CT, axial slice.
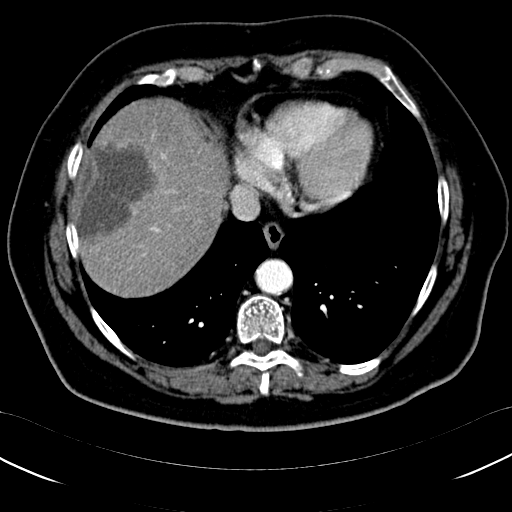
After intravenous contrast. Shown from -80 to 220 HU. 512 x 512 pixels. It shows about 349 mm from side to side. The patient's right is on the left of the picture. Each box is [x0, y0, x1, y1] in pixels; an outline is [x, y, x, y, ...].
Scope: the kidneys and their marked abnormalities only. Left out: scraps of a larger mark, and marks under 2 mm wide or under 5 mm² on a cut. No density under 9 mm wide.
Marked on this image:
This slice is about 4 cm above the level of the kidneys and shows no kidney.